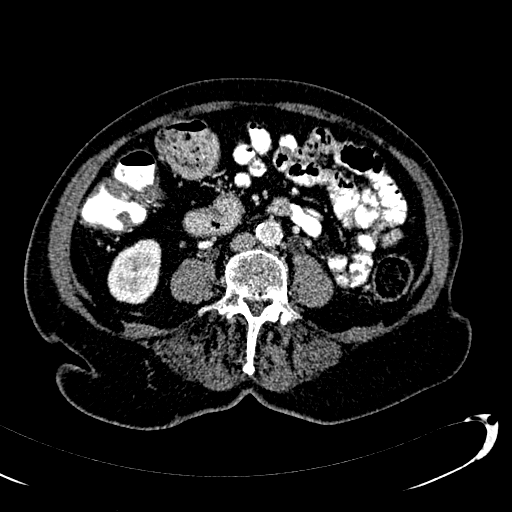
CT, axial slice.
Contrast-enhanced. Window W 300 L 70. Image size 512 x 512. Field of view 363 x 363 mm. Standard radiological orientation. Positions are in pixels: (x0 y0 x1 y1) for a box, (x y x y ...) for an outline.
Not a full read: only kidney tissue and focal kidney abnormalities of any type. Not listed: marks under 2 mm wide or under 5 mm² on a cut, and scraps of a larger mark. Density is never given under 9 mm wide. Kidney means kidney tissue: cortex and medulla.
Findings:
Right kidney (107 238 163 305), at the level of its lower pole. No left kidney on this image.
No abnormality is recorded in the right kidney on this cut.